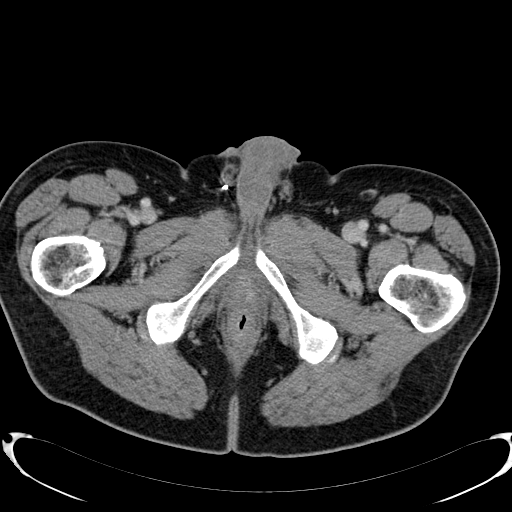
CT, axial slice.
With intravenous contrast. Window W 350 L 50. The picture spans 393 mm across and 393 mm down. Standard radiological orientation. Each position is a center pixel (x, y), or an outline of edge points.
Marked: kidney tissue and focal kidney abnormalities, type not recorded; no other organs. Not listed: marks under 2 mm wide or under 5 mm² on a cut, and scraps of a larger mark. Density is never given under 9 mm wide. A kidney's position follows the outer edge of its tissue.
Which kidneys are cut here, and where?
No kidney is on this slice, which lies about 22 cm below the level of the kidneys.
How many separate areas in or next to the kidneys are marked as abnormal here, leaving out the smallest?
None.